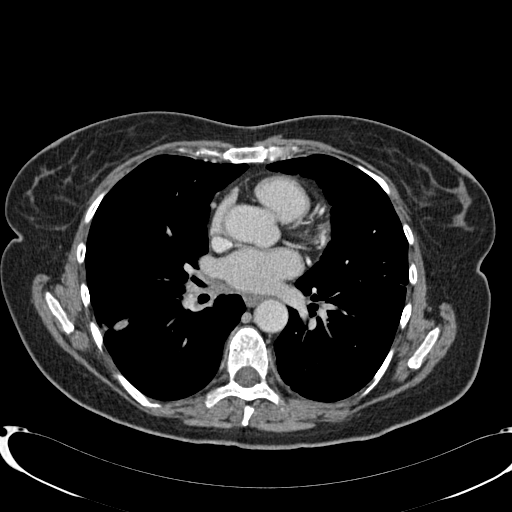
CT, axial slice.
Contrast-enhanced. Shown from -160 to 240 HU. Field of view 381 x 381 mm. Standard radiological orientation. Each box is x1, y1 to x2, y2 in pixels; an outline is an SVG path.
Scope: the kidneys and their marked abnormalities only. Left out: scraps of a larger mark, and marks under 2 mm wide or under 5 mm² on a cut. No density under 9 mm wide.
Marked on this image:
No kidney is on this slice, which lies roughly 12 cm above the level of the kidneys.